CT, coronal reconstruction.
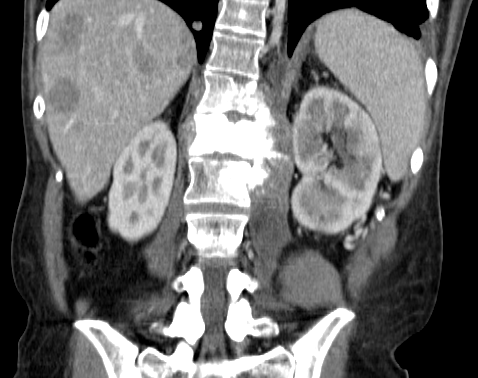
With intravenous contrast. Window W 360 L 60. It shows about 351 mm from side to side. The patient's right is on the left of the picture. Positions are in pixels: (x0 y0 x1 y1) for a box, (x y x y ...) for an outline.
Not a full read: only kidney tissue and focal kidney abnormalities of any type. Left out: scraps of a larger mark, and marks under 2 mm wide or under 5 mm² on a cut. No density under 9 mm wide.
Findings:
Right kidney (106 121 178 243). The left renal parenchyma is at (291 84 384 234).
No focal abnormality is recorded in the right kidney on this cut.